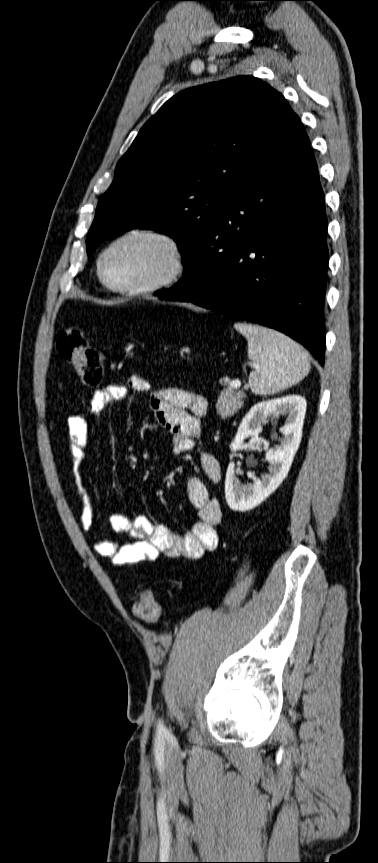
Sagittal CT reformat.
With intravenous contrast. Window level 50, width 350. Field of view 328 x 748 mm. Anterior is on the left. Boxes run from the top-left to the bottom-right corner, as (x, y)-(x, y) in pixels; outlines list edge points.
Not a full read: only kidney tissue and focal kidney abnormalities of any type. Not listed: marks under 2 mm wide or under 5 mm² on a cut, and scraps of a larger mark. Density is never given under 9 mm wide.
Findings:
Left kidney tissue: outline (289, 394) (298, 394) (300, 396) (303, 396) (307, 401) (300, 445) (295, 454) (292, 465) (284, 481) (266, 500) (264, 500) (252, 510) (249, 510) (247, 512) (236, 512) (226, 502) (225, 477) (228, 464) (233, 461) (235, 465) (235, 476) (237, 480) (241, 483) (252, 483) (255, 477) (258, 477) (261, 474) (268, 474) (270, 472) (270, 466) (267, 458) (267, 452) (270, 448) (277, 446) (280, 443) (277, 438) (279, 438) (283, 434) (281, 429) (284, 424) (286, 416) (277, 415) (272, 417) (261, 428) (257, 436) (245, 439) (245, 442) (242, 444) (244, 448) (241, 448) (239, 450) (231, 450) (230, 446) (231, 443) (234, 441) (234, 438) (239, 430) (240, 422) (253, 405) (265, 400) (270, 400) (272, 398) (280, 398) (282, 396) (287, 396).
The left kidney shows no marked focal lesion here.